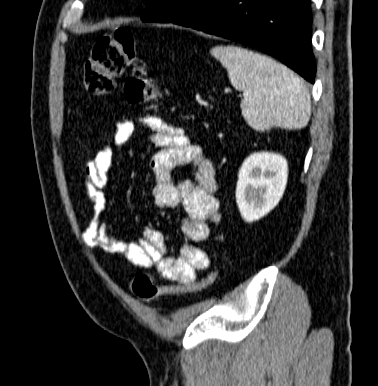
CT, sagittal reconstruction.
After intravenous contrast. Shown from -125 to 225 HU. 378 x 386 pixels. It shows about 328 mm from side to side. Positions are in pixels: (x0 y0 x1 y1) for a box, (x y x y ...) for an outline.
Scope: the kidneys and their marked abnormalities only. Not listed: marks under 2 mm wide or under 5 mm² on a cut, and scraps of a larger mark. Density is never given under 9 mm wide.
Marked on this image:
Left kidney (233 150 290 225).
No lesion is recorded in the left kidney on this cut.